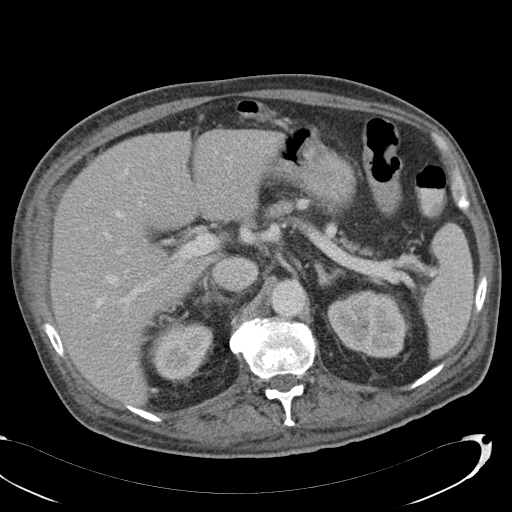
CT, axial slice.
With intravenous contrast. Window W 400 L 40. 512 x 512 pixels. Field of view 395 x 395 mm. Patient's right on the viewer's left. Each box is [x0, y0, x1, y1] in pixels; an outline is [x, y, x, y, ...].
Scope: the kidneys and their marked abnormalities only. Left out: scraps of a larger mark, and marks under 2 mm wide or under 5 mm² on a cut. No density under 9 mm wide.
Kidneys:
The right renal parenchyma is at [148, 321, 215, 382]. The left renal parenchyma is at [326, 290, 409, 360], at the level of its upper pole.
No abnormality is recorded in the left kidney on this cut.